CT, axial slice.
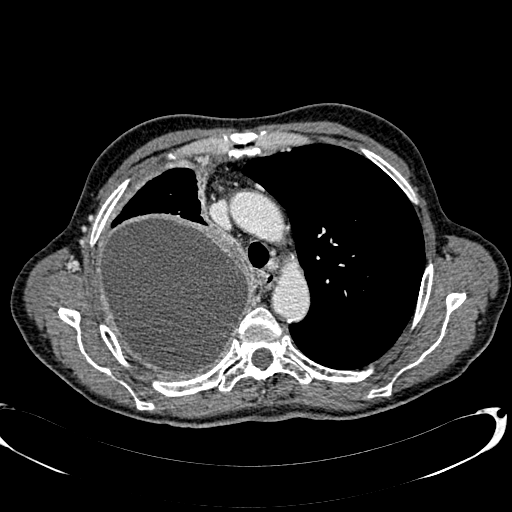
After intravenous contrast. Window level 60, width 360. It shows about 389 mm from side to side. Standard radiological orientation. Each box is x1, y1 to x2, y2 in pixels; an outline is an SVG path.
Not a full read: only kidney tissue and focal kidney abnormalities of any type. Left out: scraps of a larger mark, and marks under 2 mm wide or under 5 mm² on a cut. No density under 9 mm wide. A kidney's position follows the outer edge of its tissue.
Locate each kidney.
No kidney is on this slice, which lies about 20 cm above the level of the kidney.
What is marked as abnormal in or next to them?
None.